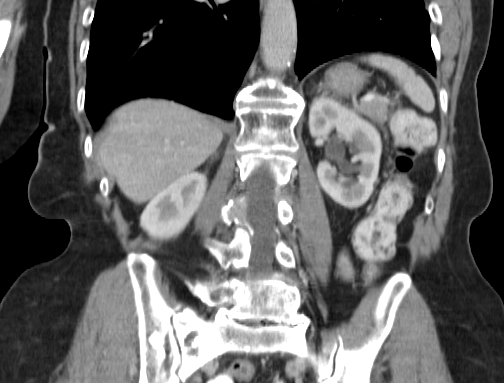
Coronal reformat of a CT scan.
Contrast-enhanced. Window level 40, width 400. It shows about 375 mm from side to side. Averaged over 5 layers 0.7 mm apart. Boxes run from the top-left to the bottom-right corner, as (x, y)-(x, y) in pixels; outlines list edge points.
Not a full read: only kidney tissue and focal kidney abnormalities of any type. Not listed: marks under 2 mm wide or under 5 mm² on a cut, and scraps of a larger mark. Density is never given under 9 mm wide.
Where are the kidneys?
Right kidney tissue: outline (187, 173) (202, 173) (206, 178) (204, 196) (197, 210) (181, 229) (174, 235) (168, 238) (162, 238) (150, 234) (141, 224) (142, 212) (153, 198). Left kidney tissue: outline (316, 99) (330, 99) (337, 101) (344, 108) (353, 109) (355, 113) (369, 122) (381, 136) (379, 169) (376, 185) (368, 200) (355, 209) (349, 209) (336, 202) (321, 187) (319, 182) (317, 175) (317, 166) (321, 162) (330, 164) (330, 166) (333, 169) (333, 172) (338, 174) (338, 181) (356, 181) (358, 179) (358, 175) (360, 172) (362, 161) (355, 147) (335, 127) (333, 127) (327, 133) (324, 133) (322, 135) (314, 136) (311, 133) (309, 126) (310, 109) (313, 101).
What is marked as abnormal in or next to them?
No lesion is recorded in either kidney on this cut.